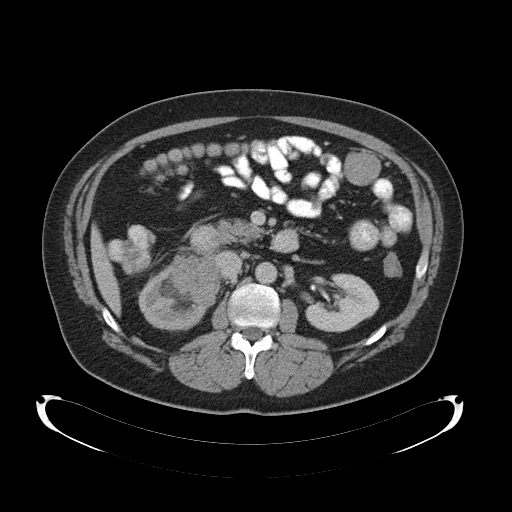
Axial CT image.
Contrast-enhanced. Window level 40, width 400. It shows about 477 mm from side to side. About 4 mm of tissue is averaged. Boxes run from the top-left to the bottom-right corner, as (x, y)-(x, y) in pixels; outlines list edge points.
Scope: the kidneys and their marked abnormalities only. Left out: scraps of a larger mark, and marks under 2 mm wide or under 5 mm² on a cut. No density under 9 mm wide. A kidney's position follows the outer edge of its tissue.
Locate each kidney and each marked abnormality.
Right kidney tissue: in two parts, outline (177, 257) (178, 258) (175, 265) (175, 268) (179, 273) (180, 281) (178, 283) (183, 293) (172, 283) (168, 281) (163, 285) (160, 290) (164, 297) (172, 298) (174, 300) (174, 311) (176, 313) (182, 315) (188, 309) (198, 306) (199, 305) (193, 300) (192, 295) (201, 302) (214, 303) (205, 310) (202, 317) (194, 325) (187, 329) (169, 330) (156, 328) (147, 320) (143, 311) (141, 311) (140, 309) (140, 293) (142, 292) (147, 282) (164, 268) (167, 267) (169, 263) and (200, 256)-(221, 278), cut through its mid portion. The left renal parenchyma is at (305, 272)-(382, 333); the slice crosses its mid portion.
- 55 by 37 mm lesion of the right kidney, anteromedial part, outline (184, 253) (197, 256) (203, 260) (209, 266) (209, 268) (212, 268) (213, 270) (217, 271) (213, 273) (219, 276) (215, 279) (219, 281) (219, 289) (217, 292) (218, 295) (214, 302) (200, 302) (195, 298) (193, 294) (183, 292) (180, 289) (178, 281) (182, 280) (180, 280) (179, 274) (175, 269) (175, 264) (177, 259) (180, 258) (176, 257); mean about 60 HU, close to the kidney tissue beside it (about 60 HU).
No focal abnormality is marked in the left kidney on this image.